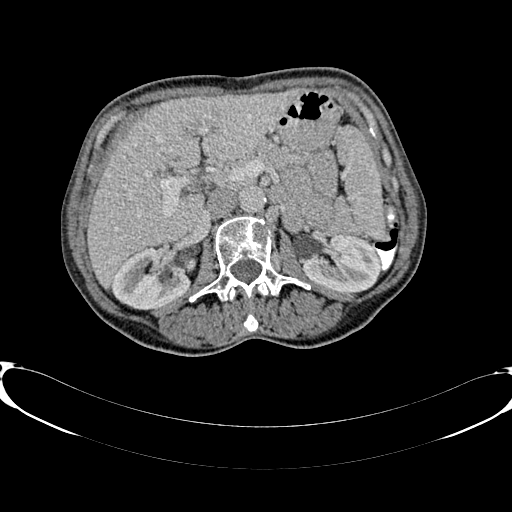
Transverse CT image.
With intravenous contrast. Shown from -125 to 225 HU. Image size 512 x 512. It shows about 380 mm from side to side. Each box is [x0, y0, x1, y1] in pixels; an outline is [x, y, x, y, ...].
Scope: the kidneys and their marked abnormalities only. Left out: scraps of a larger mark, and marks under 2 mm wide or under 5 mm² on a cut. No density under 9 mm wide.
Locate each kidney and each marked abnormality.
Right kidney tissue: outline [146, 249, 153, 249, 162, 255, 167, 263, 168, 273, 168, 271, 172, 274, 188, 271, 192, 280, 191, 286, 179, 300, 152, 310, 134, 309, 125, 306, 117, 298, 114, 289, 112, 288, 114, 280, 121, 267, 133, 256, 145, 251], cut through its mid portion. Left kidney tissue: outline [336, 235, 356, 236, 370, 243, 377, 251, 381, 263, 381, 272, 379, 279, 369, 290, 359, 292, 357, 294, 346, 294, 343, 292, 331, 291, 311, 282, 305, 275, 303, 271, 302, 259, 324, 259, 329, 263, 333, 264, 334, 258, 343, 257, 338, 256, 339, 255, 331, 249, 330, 241, 334, 239, 330, 237, 335, 237]; the slice crosses its mid portion.
No focal lesion is recorded in the left kidney on this cut.